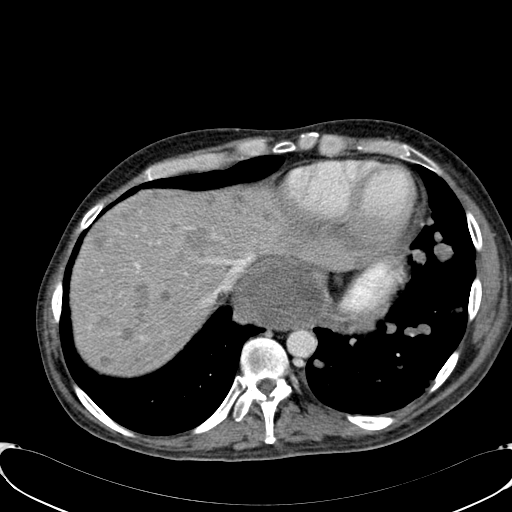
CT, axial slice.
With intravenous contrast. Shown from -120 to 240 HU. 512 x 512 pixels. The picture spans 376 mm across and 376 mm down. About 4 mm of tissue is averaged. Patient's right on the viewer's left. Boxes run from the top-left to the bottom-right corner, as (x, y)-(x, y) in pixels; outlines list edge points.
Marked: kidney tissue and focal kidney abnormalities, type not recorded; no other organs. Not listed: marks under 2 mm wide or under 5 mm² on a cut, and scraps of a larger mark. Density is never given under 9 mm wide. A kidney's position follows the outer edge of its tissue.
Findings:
The slice lies above the level of the kidneys, by roughly 7 cm; no kidney tissue is cut.